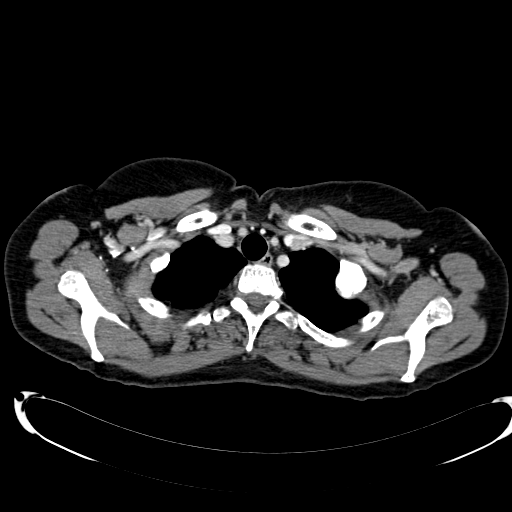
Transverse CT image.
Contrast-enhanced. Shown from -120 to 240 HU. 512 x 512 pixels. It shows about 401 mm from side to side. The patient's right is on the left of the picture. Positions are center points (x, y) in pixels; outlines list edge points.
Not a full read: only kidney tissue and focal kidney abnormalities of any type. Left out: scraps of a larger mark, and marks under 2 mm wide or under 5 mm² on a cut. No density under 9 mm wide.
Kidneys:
This slice is about 26 cm above the level of the kidneys and shows no kidney.